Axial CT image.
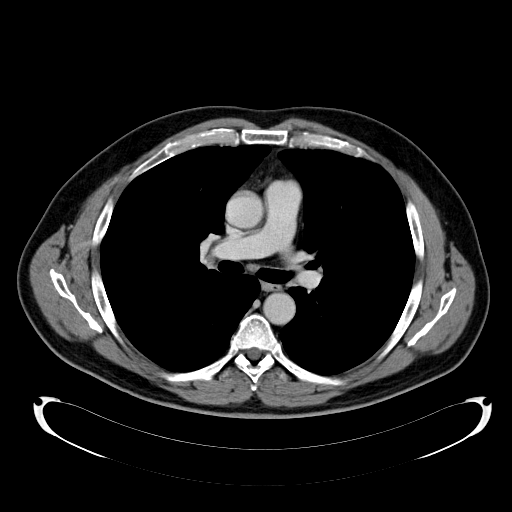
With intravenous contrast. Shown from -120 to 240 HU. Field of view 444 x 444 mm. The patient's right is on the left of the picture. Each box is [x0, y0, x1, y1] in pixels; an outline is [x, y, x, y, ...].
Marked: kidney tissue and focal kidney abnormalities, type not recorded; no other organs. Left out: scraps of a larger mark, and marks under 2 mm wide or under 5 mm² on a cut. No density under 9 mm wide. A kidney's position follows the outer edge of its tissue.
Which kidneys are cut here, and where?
No kidney is on this slice, which lies about 17 cm above the level of the kidneys.
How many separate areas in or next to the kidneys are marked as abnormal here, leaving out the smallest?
None.